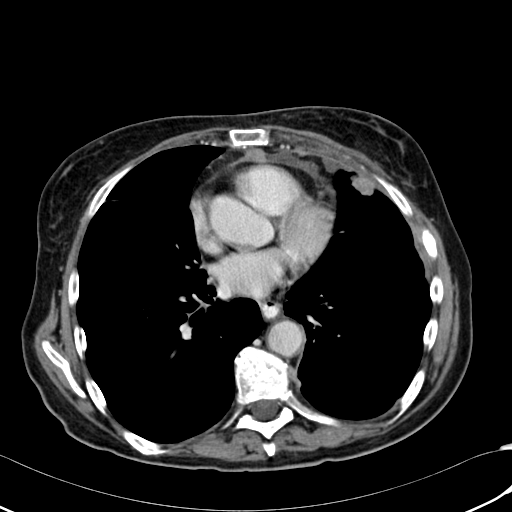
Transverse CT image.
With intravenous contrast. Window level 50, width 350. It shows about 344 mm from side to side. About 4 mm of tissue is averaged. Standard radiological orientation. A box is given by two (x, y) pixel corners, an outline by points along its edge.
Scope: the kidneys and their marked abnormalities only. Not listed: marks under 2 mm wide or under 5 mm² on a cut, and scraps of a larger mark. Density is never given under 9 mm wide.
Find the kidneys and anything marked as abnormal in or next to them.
This slice is about 10 cm above the level of the kidneys and shows no kidney.